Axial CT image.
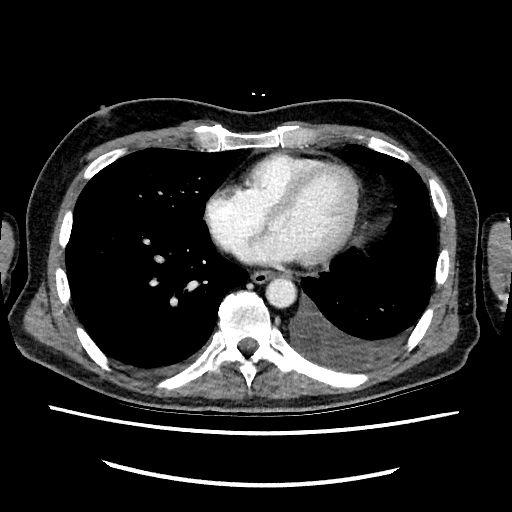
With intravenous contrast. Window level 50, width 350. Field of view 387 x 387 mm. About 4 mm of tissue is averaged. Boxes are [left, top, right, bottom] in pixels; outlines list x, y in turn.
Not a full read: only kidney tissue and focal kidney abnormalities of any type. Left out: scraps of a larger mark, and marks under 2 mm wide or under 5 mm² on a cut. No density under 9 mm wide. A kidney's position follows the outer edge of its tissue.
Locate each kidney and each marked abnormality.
The slice lies above the level of the kidney, by about 10 cm; no kidney tissue is cut.